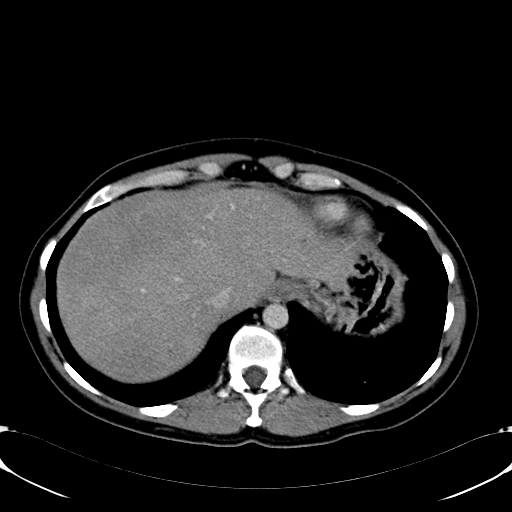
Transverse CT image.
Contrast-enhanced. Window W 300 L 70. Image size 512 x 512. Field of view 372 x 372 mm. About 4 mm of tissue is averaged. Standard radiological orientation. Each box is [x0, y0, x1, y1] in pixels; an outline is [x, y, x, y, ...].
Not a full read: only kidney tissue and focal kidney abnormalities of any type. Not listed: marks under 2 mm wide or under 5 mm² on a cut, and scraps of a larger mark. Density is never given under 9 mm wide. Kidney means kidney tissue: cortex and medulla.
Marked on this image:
No kidney is on this slice, which lies less than 3 cm above the level of the kidneys.